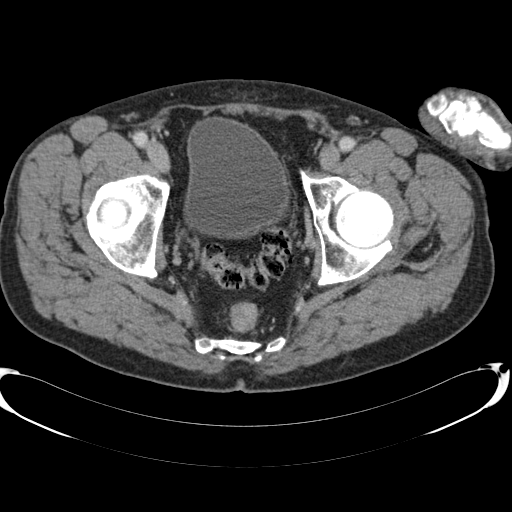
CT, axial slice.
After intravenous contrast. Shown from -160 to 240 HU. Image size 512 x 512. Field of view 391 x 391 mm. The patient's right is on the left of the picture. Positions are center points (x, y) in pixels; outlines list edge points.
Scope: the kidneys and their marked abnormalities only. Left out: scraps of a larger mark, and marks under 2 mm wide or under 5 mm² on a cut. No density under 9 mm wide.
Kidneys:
The slice lies below the level of the kidneys, by roughly 15 cm; no kidney tissue is cut.